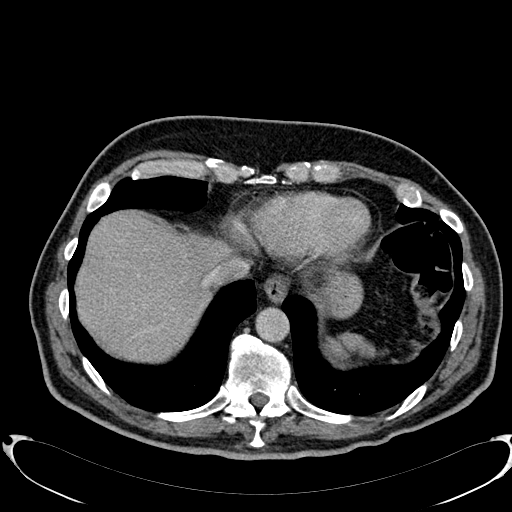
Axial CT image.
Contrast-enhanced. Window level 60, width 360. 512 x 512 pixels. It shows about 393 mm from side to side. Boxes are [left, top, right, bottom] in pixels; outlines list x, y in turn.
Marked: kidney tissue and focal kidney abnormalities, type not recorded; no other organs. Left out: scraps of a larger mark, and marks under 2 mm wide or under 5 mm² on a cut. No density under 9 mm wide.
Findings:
The slice lies above the level of the kidneys, by about 6 cm; no kidney tissue is cut.